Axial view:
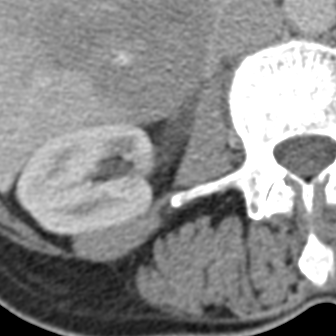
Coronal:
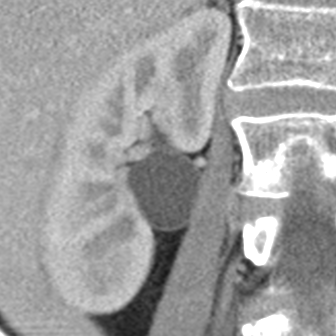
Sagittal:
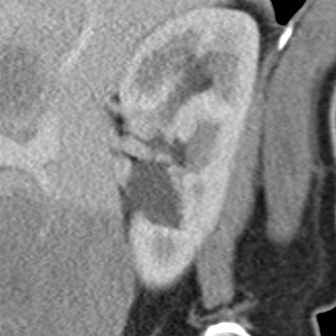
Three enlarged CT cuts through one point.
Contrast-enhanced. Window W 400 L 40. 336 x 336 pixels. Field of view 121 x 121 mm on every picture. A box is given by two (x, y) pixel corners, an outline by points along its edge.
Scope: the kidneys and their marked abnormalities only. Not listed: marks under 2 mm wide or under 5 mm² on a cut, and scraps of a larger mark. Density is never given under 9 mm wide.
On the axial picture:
Right kidney (13, 122)-(156, 239).
No focal abnormality is marked in the right kidney on this image.
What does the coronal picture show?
Right kidney tissue: (39, 5)-(233, 317).
No abnormality is recorded in the right kidney on this cut.
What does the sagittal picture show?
Right kidney tissue: (117, 5)-(262, 292).
The right kidney shows no marked abnormality here.